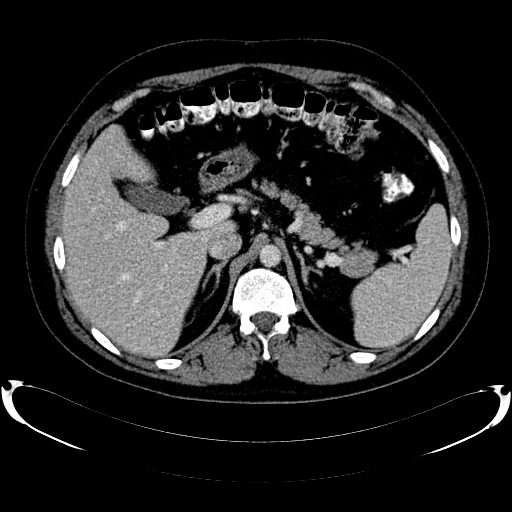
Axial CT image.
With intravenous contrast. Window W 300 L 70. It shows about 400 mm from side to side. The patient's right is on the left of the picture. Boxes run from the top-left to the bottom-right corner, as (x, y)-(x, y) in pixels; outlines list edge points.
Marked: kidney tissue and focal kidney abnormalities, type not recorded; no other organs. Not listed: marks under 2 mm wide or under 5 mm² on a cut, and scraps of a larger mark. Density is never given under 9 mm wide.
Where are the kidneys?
The slice lies above the level of the kidneys, by less than 3 cm; no kidney tissue is cut.
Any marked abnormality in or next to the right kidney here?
No.
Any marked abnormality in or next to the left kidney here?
No.